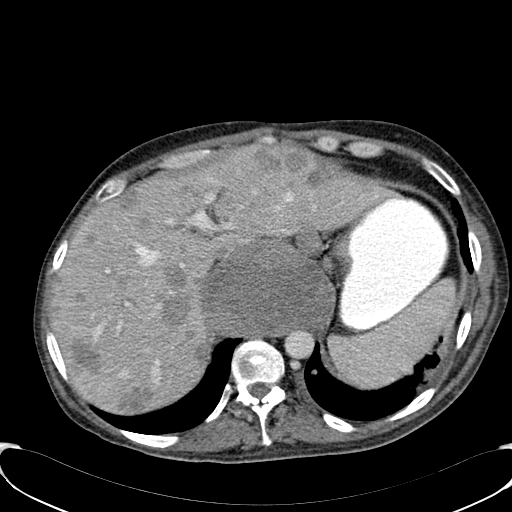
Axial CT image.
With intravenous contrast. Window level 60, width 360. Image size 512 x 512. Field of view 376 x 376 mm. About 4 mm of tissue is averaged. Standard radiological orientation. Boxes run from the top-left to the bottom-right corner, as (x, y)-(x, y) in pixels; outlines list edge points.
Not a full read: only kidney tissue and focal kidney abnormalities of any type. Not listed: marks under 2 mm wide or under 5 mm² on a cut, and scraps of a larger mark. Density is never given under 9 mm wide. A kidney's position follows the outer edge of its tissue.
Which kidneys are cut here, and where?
The slice lies above the level of the kidneys, by roughly 4 cm; no kidney tissue is cut.
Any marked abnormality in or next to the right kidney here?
No.
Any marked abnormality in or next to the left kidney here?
No.